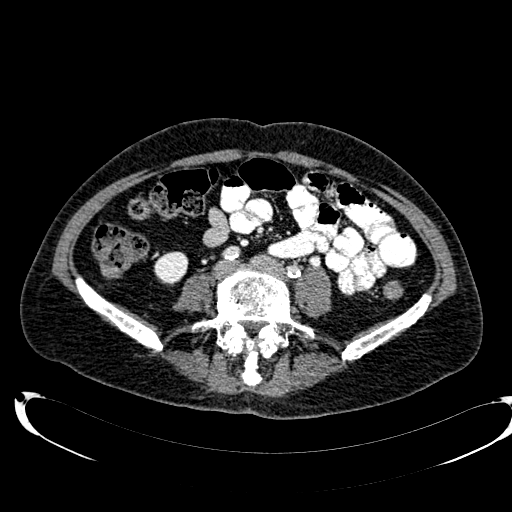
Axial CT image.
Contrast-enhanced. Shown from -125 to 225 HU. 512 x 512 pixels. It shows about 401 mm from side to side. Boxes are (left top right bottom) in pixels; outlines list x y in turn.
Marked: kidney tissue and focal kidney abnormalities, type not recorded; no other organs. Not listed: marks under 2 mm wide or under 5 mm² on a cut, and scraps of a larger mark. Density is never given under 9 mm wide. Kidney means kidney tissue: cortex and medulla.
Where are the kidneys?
Right kidney (153 250 189 284), at the level of its lower pole. The left kidney is not seen on this cut.
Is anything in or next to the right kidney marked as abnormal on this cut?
No. The right kidney shows no marked focal lesion here.
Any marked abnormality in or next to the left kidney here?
No.